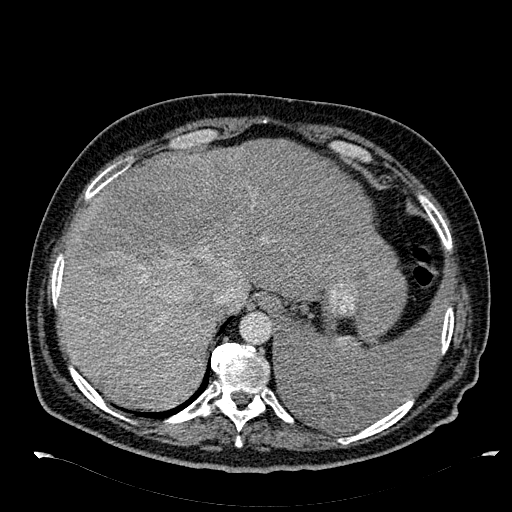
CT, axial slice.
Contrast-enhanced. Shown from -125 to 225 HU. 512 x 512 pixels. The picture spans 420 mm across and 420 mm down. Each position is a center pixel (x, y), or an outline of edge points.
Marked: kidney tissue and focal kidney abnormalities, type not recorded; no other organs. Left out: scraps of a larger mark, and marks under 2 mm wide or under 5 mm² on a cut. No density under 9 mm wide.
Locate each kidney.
This slice is roughly 6 cm above the level of the kidneys and shows no kidney.
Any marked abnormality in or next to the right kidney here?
No.
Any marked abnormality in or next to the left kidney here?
No.